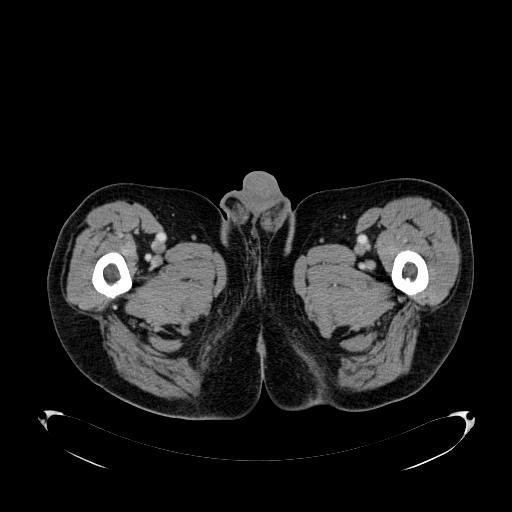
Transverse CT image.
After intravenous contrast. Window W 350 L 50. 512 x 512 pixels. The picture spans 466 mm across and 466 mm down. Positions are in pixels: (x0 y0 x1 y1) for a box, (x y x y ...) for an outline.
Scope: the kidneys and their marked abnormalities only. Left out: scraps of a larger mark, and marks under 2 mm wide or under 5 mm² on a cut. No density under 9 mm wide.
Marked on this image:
This slice is roughly 30 cm below the level of the kidneys and shows no kidney.